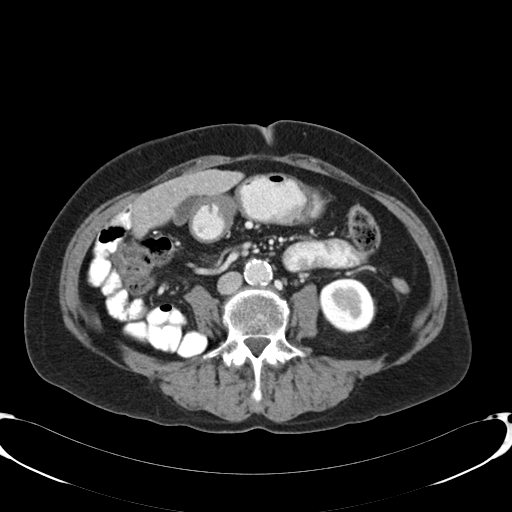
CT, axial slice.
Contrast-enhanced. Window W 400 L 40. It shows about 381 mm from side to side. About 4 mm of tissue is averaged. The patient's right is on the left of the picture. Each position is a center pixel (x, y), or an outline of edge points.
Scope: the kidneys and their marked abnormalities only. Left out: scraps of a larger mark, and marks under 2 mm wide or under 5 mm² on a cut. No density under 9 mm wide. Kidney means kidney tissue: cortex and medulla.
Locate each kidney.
The right kidney is not seen on this cut. Left kidney tissue: outline (345, 279) (355, 280) (364, 285) (364, 287) (370, 293) (372, 303) (374, 304) (374, 317) (372, 318) (371, 323) (366, 328) (360, 329) (359, 331) (344, 331) (343, 329) (337, 328) (325, 316) (323, 307) (321, 306) (321, 292) (323, 291) (325, 286) (331, 284) (332, 282), cut through its lower third.
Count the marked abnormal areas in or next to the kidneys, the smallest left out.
None.
No lesion is recorded in the left kidney on this cut.